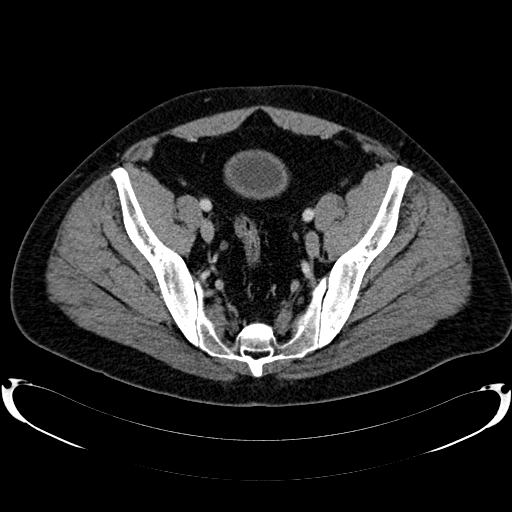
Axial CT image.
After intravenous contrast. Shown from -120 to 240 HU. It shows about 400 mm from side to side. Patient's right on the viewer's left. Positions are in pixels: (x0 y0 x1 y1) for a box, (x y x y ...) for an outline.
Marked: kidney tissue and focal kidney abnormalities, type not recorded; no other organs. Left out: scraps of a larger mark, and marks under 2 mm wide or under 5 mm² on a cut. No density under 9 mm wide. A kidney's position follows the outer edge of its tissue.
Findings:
No kidney is on this slice, which lies about 13 cm below the level of the kidneys.